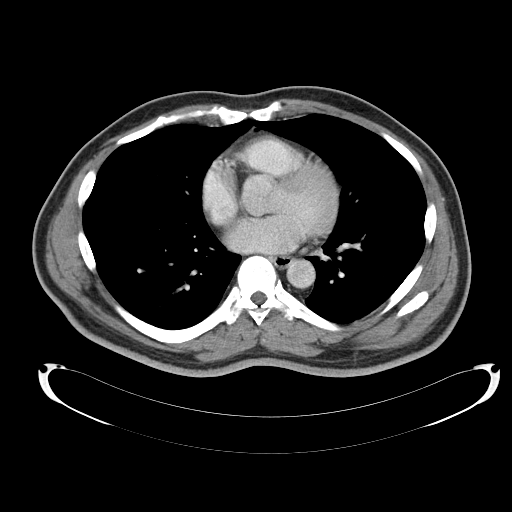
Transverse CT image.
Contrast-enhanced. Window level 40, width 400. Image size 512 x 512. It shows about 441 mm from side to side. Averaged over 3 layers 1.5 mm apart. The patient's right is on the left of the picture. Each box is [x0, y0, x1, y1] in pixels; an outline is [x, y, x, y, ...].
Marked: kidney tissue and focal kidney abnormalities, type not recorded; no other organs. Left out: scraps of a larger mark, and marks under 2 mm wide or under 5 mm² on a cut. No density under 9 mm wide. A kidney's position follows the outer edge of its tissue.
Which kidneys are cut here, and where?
This slice is roughly 10 cm above the level of the kidneys and shows no kidney.
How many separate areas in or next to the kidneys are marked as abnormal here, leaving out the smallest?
None.